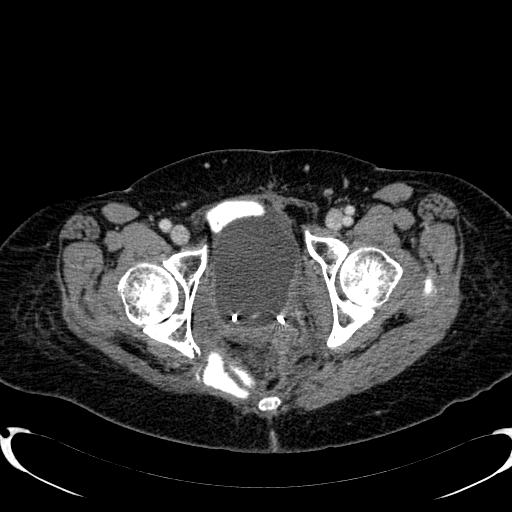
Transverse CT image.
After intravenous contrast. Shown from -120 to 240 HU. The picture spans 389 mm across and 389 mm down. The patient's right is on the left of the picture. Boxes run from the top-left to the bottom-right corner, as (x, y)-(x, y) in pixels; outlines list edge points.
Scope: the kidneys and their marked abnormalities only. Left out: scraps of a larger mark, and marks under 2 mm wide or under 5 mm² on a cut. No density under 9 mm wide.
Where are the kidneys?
This slice is roughly 18 cm below the level of the kidneys and shows no kidney.
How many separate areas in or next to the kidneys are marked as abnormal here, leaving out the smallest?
None.